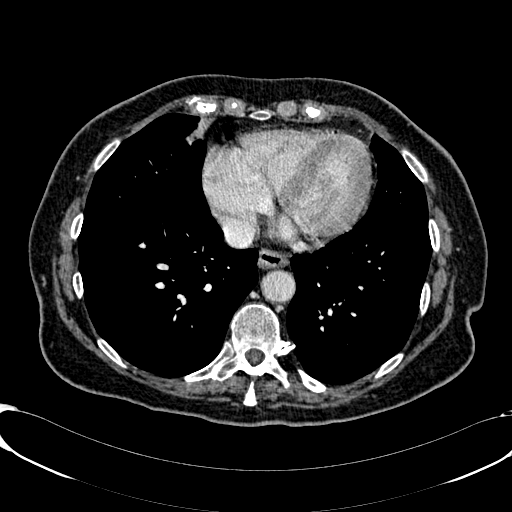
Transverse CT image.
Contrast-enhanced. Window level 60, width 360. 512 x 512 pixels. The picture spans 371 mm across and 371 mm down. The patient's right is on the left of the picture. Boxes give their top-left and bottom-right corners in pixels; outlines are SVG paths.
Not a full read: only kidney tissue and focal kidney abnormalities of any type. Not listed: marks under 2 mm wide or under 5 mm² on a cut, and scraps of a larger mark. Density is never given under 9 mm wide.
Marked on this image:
No kidney is on this slice, which lies about 5 cm above the level of the kidneys.